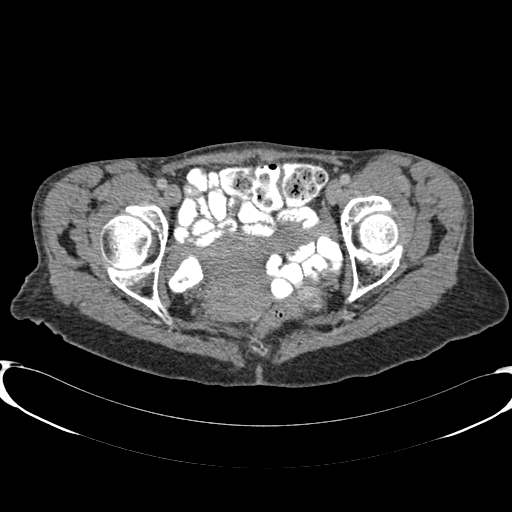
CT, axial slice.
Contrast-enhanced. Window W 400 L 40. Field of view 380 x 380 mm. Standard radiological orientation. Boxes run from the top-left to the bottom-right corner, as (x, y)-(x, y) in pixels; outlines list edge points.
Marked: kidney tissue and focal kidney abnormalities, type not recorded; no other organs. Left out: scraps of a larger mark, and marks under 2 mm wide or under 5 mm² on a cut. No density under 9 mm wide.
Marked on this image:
This slice is roughly 13 cm below the level of the kidneys and shows no kidney.